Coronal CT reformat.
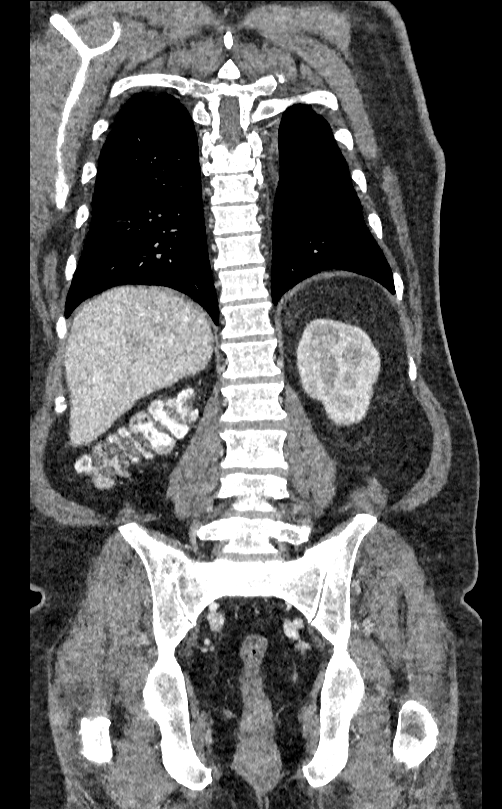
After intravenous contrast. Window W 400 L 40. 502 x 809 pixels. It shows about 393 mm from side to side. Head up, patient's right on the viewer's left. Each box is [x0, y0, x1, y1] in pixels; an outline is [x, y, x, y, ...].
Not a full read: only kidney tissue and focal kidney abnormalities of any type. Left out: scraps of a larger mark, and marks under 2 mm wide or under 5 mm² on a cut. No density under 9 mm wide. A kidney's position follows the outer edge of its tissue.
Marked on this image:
The right kidney is not seen on this cut. Left kidney tissue: [296, 317, 382, 425].
No focal abnormality is marked in the left kidney on this image.